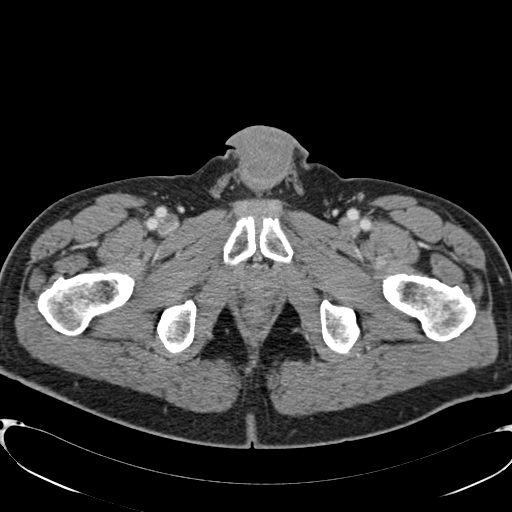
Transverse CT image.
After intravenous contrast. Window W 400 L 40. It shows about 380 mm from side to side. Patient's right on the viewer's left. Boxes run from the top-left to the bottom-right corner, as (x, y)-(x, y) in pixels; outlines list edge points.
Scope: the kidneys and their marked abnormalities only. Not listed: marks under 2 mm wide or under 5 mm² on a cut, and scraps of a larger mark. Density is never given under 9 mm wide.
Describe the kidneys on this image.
This slice is roughly 21 cm below the level of the kidney and shows no kidney.